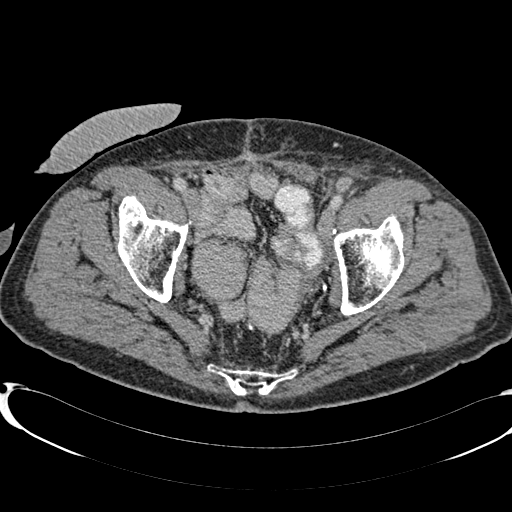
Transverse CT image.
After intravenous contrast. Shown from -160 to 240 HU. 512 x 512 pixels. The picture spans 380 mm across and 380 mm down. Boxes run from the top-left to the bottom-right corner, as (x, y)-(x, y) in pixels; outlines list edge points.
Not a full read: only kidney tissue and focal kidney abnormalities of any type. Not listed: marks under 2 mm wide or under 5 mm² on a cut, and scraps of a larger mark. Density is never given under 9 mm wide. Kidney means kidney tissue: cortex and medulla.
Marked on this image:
The slice lies below the level of the kidney, by roughly 12 cm; no kidney tissue is cut.